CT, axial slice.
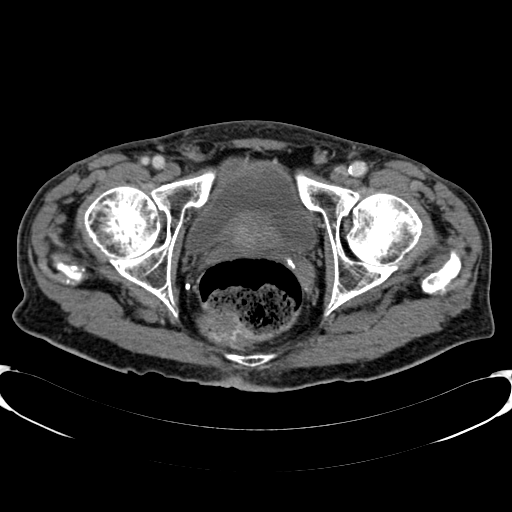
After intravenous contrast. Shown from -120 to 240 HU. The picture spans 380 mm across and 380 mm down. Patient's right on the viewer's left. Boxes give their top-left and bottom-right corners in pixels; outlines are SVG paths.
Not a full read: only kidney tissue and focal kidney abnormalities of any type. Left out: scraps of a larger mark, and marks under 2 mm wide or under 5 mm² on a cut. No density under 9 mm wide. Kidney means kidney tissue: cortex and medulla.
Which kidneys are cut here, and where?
This slice is roughly 20 cm below the level of the kidneys and shows no kidney.
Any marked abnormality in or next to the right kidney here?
No.
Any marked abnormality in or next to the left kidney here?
No.